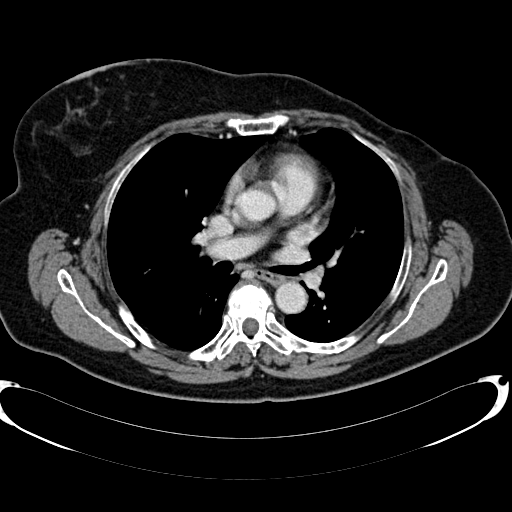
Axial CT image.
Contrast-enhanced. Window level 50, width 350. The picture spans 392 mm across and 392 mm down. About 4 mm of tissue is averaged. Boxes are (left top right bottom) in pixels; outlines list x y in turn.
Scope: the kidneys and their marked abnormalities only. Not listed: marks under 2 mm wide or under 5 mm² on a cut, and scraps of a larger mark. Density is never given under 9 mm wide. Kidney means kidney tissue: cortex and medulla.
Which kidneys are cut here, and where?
No kidney is on this slice, which lies about 13 cm above the level of the kidneys.
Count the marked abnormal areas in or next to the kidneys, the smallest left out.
None.